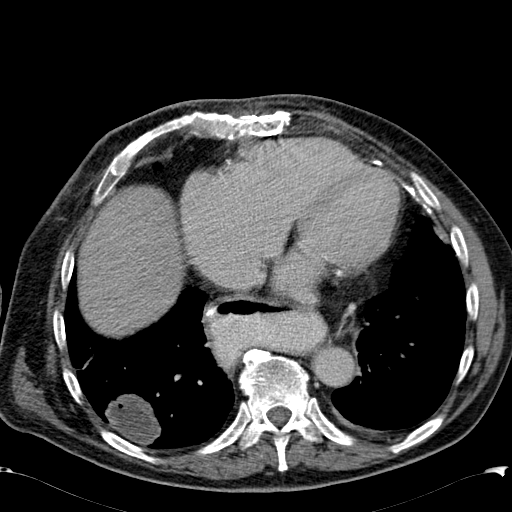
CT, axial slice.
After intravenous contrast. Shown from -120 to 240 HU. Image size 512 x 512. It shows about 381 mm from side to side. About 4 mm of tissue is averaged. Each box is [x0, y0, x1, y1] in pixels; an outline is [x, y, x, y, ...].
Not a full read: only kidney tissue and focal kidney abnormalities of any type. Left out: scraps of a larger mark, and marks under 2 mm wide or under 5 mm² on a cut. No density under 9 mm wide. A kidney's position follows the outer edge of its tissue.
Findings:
This slice is about 7 cm above the level of the kidneys and shows no kidney.